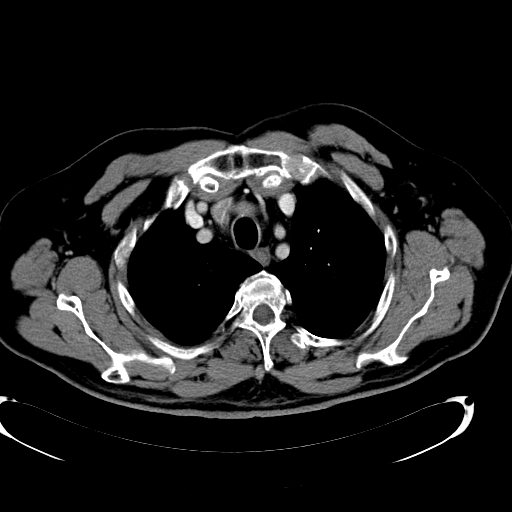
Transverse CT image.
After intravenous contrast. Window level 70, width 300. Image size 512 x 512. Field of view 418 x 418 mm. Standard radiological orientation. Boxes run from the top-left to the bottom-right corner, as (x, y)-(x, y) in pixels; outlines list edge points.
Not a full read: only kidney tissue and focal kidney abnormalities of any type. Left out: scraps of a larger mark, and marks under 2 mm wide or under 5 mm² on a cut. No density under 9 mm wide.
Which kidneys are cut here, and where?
No kidney is on this slice, which lies roughly 23 cm above the level of the kidneys.
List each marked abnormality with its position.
None.